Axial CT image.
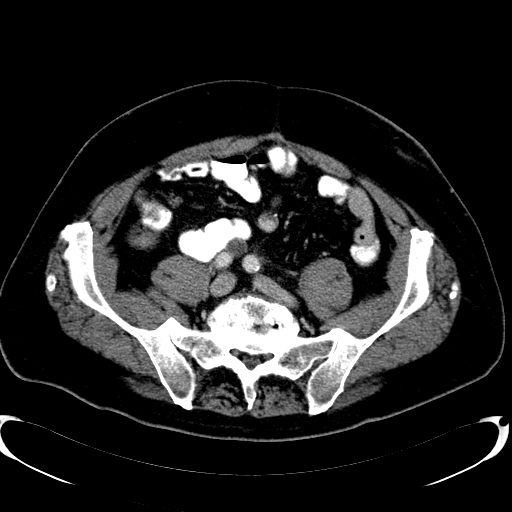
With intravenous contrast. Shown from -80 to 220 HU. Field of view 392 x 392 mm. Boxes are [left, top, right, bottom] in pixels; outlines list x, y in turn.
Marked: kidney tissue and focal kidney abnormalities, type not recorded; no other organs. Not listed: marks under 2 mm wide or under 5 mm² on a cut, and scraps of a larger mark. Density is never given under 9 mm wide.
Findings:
This slice is about 5 cm below the level of the kidneys and shows no kidney.